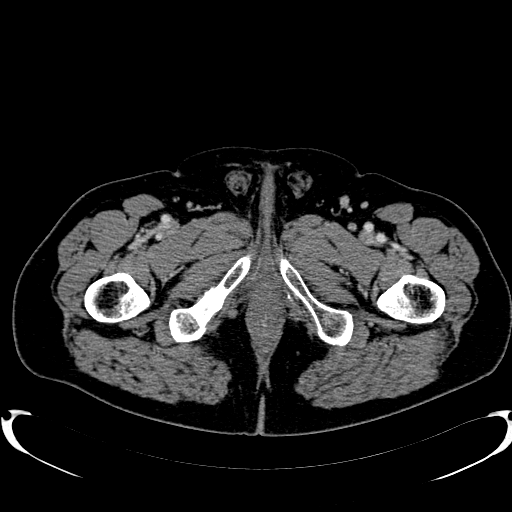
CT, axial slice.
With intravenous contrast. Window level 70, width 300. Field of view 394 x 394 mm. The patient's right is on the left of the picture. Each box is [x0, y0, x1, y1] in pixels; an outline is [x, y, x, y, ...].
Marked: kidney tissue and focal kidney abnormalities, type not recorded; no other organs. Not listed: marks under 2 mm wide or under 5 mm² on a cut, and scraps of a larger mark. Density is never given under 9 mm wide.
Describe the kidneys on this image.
No kidney is on this slice, which lies roughly 23 cm below the level of the kidneys.